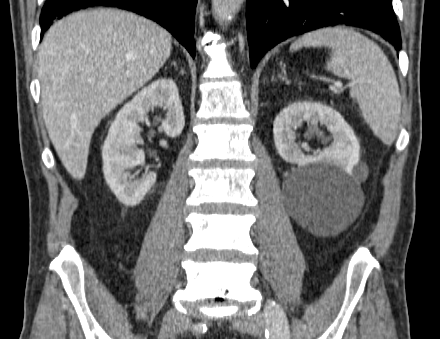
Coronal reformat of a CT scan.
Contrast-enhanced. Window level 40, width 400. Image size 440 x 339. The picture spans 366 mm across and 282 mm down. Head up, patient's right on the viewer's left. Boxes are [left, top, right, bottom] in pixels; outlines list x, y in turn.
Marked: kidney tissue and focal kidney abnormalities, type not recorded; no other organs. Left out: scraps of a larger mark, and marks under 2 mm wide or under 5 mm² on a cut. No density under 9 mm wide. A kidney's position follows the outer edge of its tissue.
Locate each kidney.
Right kidney [100, 76, 187, 208]. Left kidney tissue: outline [305, 101, 313, 101, 315, 103, 321, 103, 323, 105, 329, 106, 341, 114, 355, 132, 359, 148, 359, 159, 361, 162, 351, 170, 352, 175, 348, 175, 344, 170, 331, 163, 310, 163, 297, 167, 297, 164, 295, 162, 286, 162, 278, 150, 274, 139, 275, 118, 285, 106, 291, 105, 293, 103, 303, 103].
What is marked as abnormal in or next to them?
The left kidney has a lesion of 78 by 67 mm, outline [310, 162, 331, 162, 333, 164, 340, 166, 350, 175, 352, 173, 351, 168, 359, 162, 365, 162, 368, 166, 368, 175, 366, 180, 361, 185, 364, 202, 359, 215, 348, 229, 346, 229, 340, 234, 336, 234, 328, 238, 316, 238, 312, 234, 303, 229, 287, 213, 283, 204, 282, 186, 284, 178, 292, 168, 296, 168, 302, 164, 308, 164]; average density 5 HU, near water density.
No lesion is recorded in the right kidney on this cut.